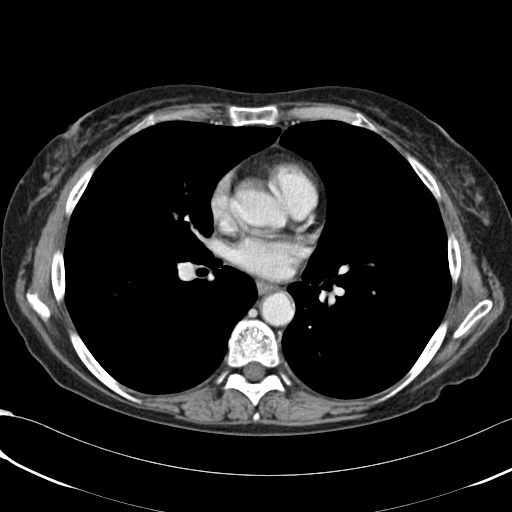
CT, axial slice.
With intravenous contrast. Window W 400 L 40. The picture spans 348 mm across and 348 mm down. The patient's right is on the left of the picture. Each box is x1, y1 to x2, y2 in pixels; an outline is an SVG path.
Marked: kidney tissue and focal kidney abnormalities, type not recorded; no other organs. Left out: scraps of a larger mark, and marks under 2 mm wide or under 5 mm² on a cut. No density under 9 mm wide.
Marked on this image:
This slice is roughly 13 cm above the level of the kidneys and shows no kidney.